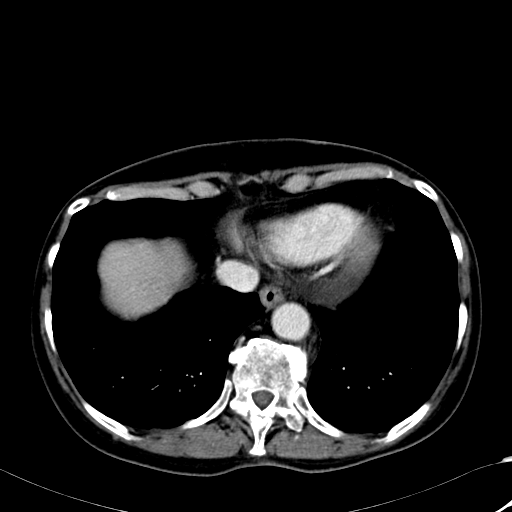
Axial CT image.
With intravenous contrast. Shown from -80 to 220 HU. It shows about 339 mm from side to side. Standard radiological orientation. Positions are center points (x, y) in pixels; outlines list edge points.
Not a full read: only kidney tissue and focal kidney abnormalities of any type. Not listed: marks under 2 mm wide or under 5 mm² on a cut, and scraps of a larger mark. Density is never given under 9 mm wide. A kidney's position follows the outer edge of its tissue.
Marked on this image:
No kidney is on this slice, which lies roughly 4 cm above the level of the kidney.